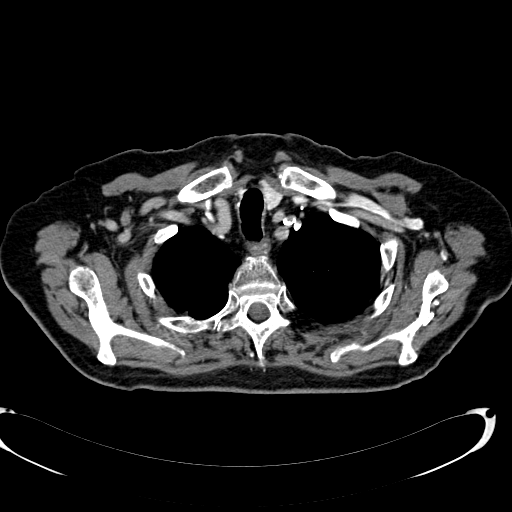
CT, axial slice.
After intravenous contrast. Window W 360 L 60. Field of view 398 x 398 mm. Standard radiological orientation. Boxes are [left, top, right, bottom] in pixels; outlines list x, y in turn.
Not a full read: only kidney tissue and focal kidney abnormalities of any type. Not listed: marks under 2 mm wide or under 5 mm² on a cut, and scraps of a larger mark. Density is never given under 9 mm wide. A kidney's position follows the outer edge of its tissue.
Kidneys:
No kidney is on this slice, which lies roughly 23 cm above the level of the kidneys.